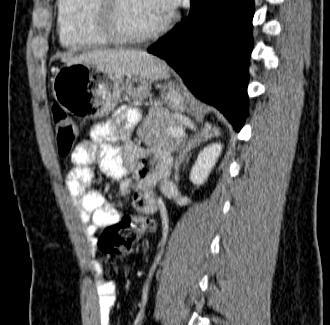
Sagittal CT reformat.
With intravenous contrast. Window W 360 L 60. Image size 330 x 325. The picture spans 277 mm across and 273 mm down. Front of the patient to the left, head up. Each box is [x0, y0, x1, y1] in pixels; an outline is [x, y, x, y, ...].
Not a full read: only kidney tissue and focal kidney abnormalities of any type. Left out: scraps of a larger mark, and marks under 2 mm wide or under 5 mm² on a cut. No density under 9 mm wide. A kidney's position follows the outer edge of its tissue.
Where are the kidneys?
Left kidney tissue: outline [213, 143, 219, 143, 222, 145, 222, 151, 220, 153, 217, 161, 214, 164, 210, 175, 208, 176, 207, 180, 204, 184, 201, 184, 199, 186, 196, 184, 193, 184, 191, 180, 191, 172, 193, 169, 193, 166, 197, 161, 197, 159, 201, 152, 208, 145, 211, 145].
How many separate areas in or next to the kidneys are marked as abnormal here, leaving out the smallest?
None.
No focal abnormality is marked in the left kidney on this image.